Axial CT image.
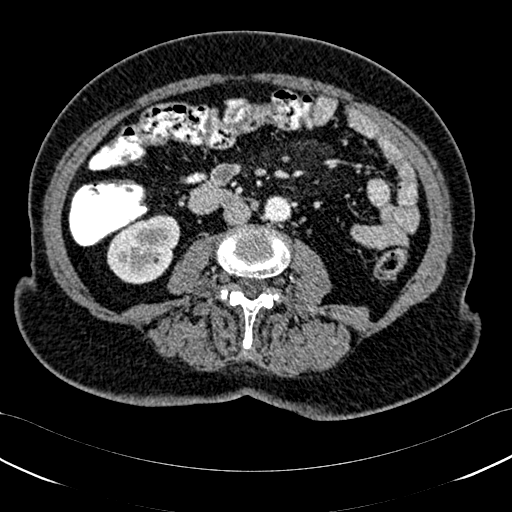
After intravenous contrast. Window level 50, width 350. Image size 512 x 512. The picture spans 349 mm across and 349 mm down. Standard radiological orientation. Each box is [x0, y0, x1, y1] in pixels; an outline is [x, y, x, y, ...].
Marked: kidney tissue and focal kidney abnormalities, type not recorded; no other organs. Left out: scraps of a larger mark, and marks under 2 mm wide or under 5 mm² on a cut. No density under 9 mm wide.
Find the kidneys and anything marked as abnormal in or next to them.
The right renal parenchyma is at [107, 214, 181, 285], cut through its lower third. The left kidney is not seen on this cut.
[{"finding": "lesion", "kidney": "right", "notes": "under 5 mm on this cut", "location": "[152, 257, 160, 265]"}]